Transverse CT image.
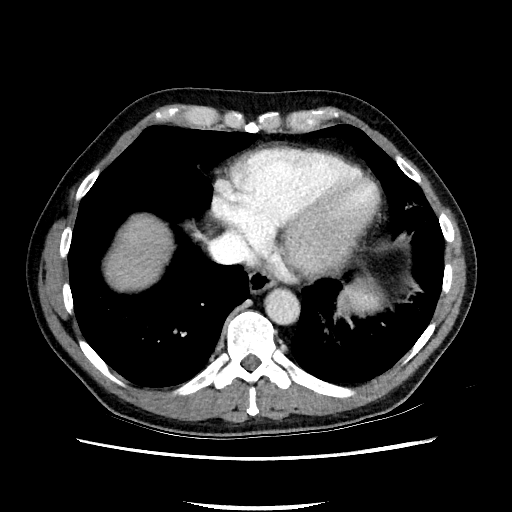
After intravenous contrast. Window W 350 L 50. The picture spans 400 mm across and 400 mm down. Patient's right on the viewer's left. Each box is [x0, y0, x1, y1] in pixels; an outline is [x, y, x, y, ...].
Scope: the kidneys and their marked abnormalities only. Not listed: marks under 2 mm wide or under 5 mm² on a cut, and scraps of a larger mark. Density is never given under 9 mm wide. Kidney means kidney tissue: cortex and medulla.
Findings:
The slice lies above the level of the kidneys, by roughly 6 cm; no kidney tissue is cut.